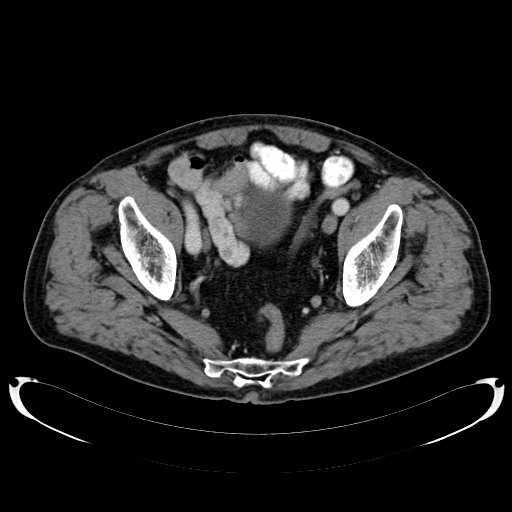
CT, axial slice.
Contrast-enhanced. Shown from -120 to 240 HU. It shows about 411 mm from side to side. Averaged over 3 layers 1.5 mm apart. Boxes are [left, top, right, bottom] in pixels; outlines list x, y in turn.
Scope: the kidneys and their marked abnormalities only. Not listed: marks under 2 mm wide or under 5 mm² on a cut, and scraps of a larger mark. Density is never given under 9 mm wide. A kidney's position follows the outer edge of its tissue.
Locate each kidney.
No kidney is on this slice, which lies about 11 cm below the level of the kidneys.
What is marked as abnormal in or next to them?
None.